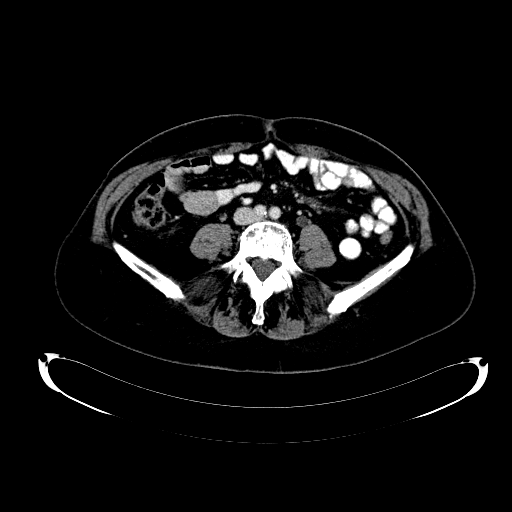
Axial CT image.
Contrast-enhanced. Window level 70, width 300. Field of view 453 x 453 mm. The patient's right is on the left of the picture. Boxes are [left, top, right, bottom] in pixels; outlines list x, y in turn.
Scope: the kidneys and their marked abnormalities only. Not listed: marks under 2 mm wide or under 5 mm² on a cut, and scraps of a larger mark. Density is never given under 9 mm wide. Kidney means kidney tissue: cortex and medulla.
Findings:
This slice is less than 3 cm below the level of the kidneys and shows no kidney.